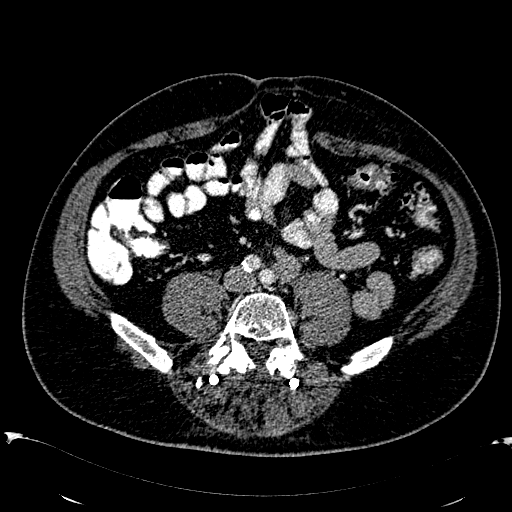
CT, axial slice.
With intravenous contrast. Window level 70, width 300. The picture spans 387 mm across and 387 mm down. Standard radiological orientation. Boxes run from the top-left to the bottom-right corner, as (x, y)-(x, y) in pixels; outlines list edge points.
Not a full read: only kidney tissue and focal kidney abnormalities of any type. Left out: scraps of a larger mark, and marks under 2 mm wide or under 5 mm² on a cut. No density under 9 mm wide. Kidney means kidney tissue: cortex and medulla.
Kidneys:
This slice is roughly 4 cm below the level of the kidneys and shows no kidney.